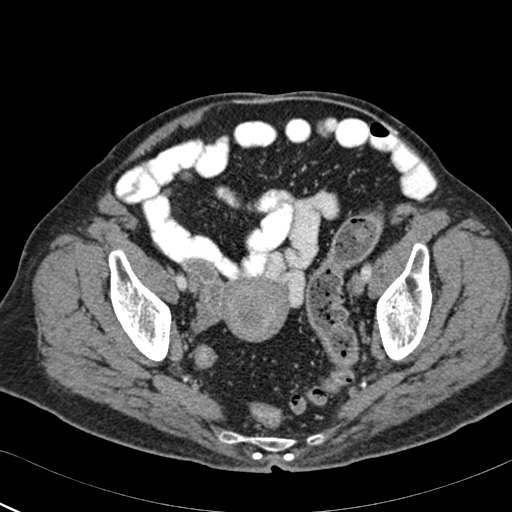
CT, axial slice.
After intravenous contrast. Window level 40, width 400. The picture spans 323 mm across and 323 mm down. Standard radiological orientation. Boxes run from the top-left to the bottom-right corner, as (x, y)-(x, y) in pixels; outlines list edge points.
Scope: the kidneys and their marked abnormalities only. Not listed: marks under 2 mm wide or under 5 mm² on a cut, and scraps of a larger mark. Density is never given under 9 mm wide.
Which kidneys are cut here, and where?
No kidney is on this slice, which lies about 12 cm below the level of the kidneys.
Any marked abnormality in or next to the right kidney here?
No.
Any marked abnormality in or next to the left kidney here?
No.